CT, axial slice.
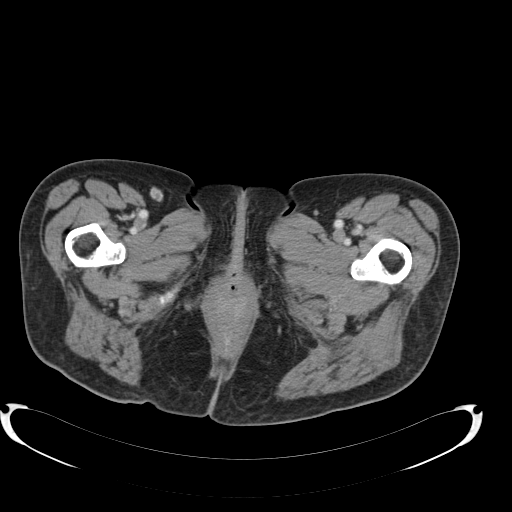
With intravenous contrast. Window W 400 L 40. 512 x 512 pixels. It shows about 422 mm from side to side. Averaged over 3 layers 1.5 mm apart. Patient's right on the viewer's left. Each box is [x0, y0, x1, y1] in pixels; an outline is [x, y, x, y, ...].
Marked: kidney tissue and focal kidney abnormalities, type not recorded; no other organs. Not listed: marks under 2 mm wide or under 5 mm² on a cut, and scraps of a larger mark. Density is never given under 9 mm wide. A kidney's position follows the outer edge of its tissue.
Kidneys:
This slice is about 25 cm below the level of the kidneys and shows no kidney.